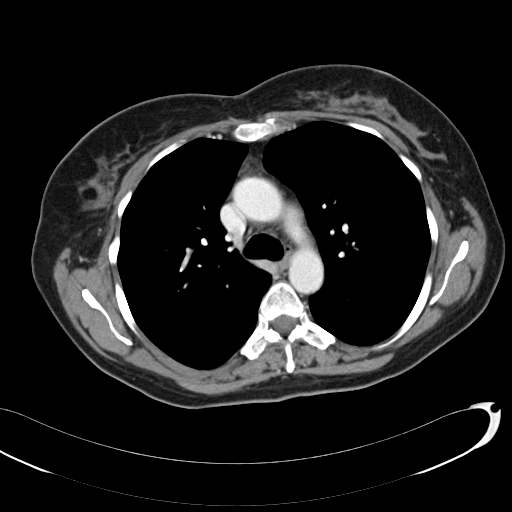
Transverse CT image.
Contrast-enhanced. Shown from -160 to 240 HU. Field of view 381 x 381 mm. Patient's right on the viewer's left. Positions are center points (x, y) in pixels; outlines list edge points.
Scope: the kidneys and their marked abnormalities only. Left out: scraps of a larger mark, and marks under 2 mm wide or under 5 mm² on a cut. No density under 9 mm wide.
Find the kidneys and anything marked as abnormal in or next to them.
This slice is about 18 cm above the level of the kidneys and shows no kidney.